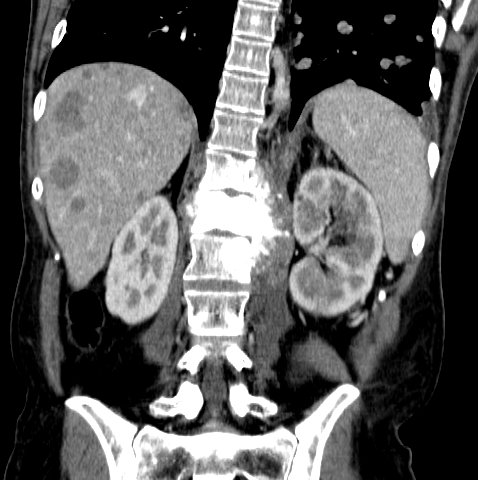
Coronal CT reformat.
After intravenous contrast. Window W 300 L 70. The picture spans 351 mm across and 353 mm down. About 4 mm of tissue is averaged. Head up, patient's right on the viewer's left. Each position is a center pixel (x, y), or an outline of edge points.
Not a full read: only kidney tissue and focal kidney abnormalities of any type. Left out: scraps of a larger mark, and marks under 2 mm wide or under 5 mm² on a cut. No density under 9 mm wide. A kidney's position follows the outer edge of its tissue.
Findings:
Right kidney tissue: outline (157, 196) (163, 197) (170, 204) (177, 223) (178, 242) (177, 252) (175, 254) (172, 269) (172, 275) (164, 299) (157, 312) (154, 313) (151, 317) (144, 319) (140, 323) (126, 323) (114, 315) (108, 309) (106, 304) (106, 287) (109, 273) (108, 268) (112, 260) (114, 242) (117, 239) (119, 233) (125, 227) (125, 225) (127, 225) (130, 222) (135, 212) (140, 206) (143, 203). Left kidney tissue: outline (319, 169) (331, 169) (343, 172) (356, 180) (357, 183) (370, 195) (378, 211) (383, 239) (380, 261) (373, 277) (371, 289) (354, 302) (350, 308) (332, 315) (324, 314) (305, 307) (290, 294) (291, 273) (294, 266) (300, 260) (304, 257) (312, 257) (321, 262) (321, 269) (327, 274) (329, 272) (327, 270) (325, 261) (335, 255) (347, 244) (352, 242) (356, 236) (356, 234) (349, 233) (345, 226) (334, 225) (334, 222) (339, 219) (335, 217) (333, 210) (330, 208) (328, 210) (330, 222) (329, 225) (323, 231) (322, 235) (316, 240) (312, 241) (307, 246) (298, 242) (297, 237) (294, 233) (293, 225) (293, 208) (295, 204) (295, 196) (298, 193) (303, 178) (309, 172).
- Focal lesion of the left kidney, at center (300, 198); under 5 mm on this cut.
The right kidney shows no marked focal lesion here.